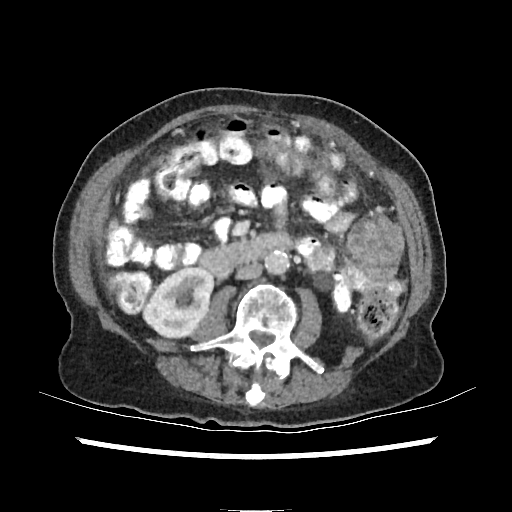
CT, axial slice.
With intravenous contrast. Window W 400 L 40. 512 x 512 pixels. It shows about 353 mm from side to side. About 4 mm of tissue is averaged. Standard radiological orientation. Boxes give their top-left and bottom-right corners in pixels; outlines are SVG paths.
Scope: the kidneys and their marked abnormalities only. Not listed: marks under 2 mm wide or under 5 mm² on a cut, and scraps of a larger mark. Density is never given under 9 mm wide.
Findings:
Right kidney tissue: x1=142 y1=266 x2=216 y2=339, at the level of its lower pole. This cut lies at the very end of the left kidney.
No focal abnormality is marked in the right kidney on this image.